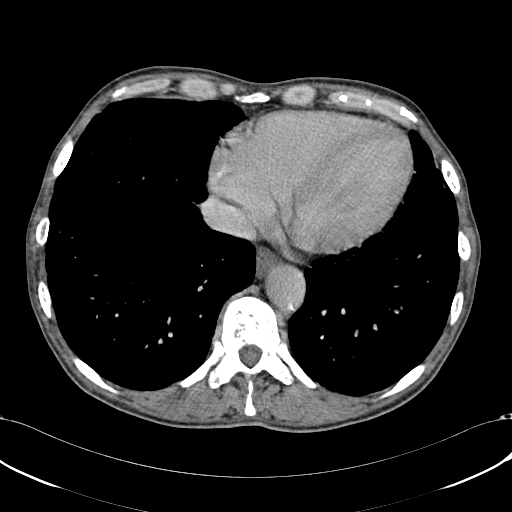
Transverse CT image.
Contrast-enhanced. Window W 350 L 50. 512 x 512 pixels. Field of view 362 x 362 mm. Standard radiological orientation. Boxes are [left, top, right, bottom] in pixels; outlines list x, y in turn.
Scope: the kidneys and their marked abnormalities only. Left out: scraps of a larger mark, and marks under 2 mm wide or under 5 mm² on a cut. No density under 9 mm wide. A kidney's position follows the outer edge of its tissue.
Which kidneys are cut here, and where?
The slice lies above the level of the kidneys, by about 5 cm; no kidney tissue is cut.
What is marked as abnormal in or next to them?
None.